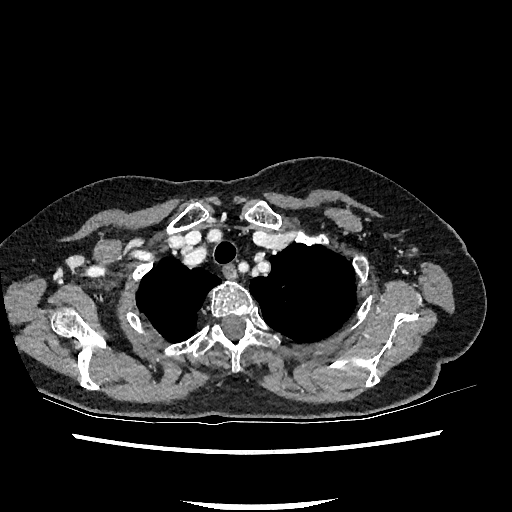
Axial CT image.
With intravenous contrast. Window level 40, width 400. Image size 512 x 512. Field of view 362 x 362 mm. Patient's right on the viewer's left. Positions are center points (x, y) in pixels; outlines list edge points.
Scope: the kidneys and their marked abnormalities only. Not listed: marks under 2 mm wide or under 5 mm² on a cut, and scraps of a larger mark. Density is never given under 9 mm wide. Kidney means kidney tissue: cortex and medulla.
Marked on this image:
This slice is roughly 24 cm above the level of the kidneys and shows no kidney.